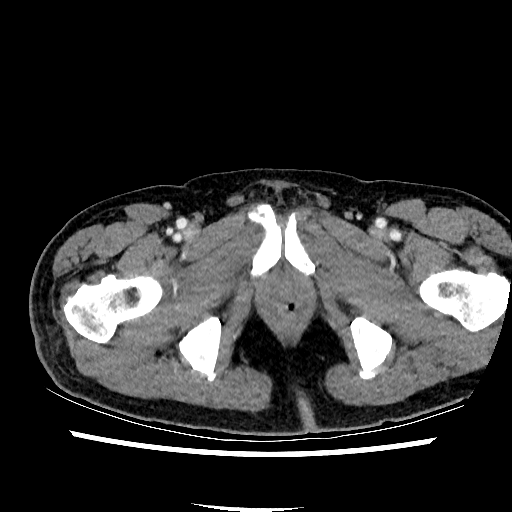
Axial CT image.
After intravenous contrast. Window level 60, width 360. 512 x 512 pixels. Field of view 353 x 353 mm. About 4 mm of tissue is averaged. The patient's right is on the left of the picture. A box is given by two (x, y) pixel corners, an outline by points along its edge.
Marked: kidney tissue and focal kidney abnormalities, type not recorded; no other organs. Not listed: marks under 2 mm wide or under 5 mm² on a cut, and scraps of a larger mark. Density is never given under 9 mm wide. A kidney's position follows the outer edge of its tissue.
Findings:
No kidney is on this slice, which lies about 21 cm below the level of the kidneys.